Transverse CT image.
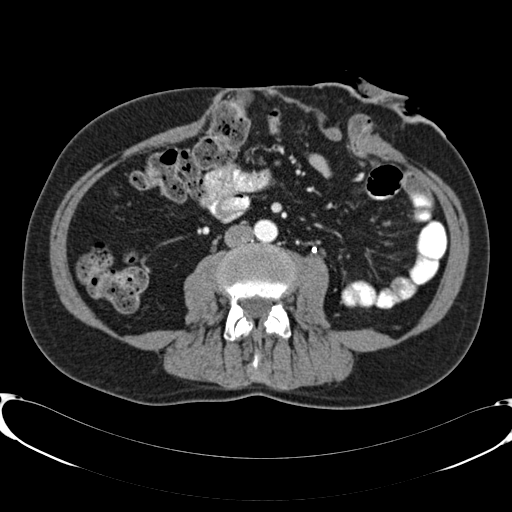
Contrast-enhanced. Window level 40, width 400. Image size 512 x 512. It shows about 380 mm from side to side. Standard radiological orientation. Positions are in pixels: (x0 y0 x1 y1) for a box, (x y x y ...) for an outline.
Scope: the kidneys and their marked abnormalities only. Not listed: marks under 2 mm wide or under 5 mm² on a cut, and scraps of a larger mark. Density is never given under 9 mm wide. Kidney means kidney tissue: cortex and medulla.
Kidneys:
This slice is less than 3 cm below the level of the kidneys and shows no kidney.